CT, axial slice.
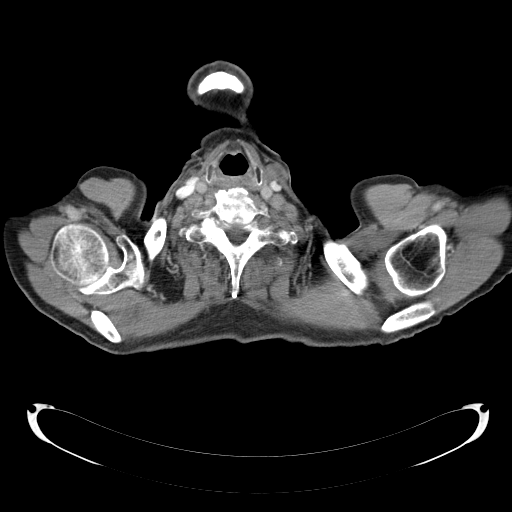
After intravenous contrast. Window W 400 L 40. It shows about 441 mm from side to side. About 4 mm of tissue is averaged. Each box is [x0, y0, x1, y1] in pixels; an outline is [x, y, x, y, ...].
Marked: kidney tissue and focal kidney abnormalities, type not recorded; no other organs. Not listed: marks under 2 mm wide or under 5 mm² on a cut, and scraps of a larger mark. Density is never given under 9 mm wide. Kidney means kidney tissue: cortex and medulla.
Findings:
The slice lies above the level of the kidneys, by about 28 cm; no kidney tissue is cut.